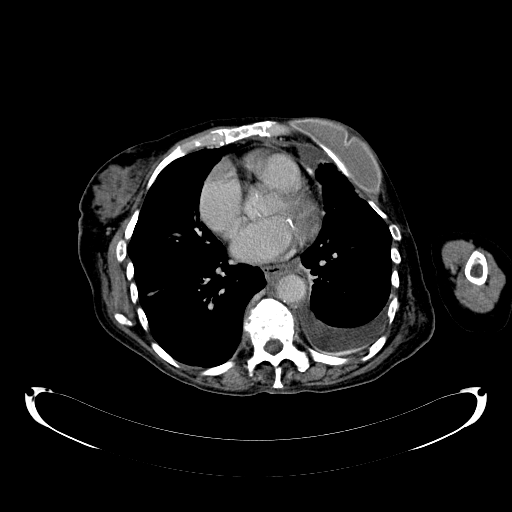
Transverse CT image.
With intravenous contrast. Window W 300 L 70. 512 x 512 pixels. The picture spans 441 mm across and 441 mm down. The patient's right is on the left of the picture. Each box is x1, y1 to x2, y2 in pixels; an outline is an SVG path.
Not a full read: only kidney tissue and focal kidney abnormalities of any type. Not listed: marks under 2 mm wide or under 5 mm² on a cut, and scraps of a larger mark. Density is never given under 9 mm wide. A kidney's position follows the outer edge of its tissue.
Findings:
The slice lies above the level of the kidneys, by roughly 7 cm; no kidney tissue is cut.